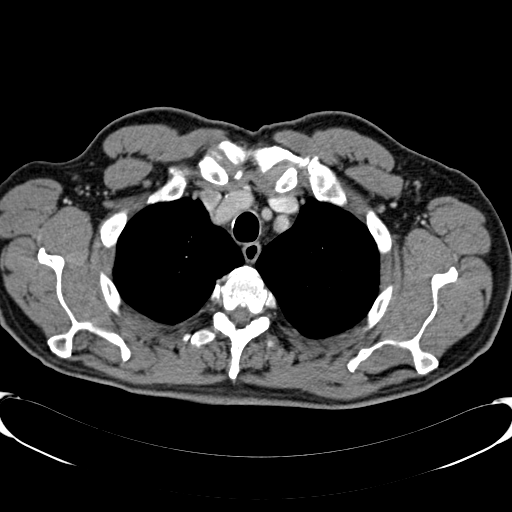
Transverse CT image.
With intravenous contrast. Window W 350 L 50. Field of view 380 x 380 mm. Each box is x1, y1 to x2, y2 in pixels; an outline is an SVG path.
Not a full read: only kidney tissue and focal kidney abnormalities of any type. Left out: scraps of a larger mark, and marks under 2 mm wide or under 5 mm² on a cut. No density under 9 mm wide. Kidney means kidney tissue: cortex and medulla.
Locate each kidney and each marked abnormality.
No kidney is on this slice, which lies about 24 cm above the level of the kidneys.